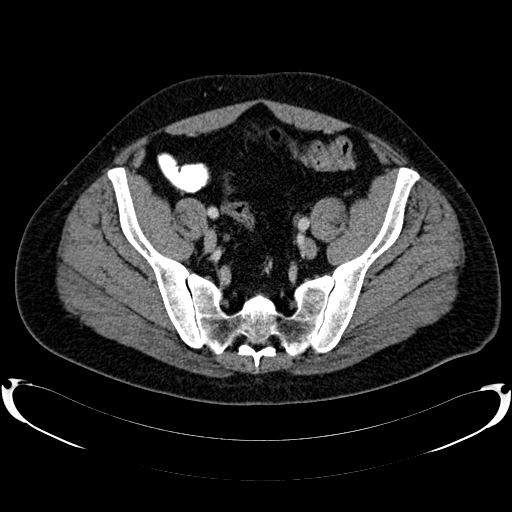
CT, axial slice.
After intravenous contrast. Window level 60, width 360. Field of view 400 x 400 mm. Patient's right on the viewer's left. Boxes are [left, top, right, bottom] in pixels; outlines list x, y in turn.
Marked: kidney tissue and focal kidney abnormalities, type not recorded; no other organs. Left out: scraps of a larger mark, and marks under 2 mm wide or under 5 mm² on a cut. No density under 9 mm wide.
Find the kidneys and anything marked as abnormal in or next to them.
This slice is roughly 12 cm below the level of the kidneys and shows no kidney.